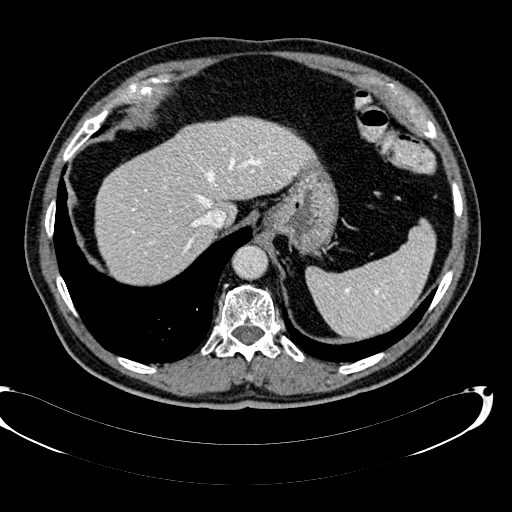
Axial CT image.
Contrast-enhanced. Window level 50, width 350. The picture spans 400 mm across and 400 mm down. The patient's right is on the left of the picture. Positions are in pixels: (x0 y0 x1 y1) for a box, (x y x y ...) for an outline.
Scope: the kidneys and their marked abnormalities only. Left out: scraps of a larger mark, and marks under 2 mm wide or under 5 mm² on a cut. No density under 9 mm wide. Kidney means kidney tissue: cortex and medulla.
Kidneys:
This slice is about 5 cm above the level of the kidney and shows no kidney.